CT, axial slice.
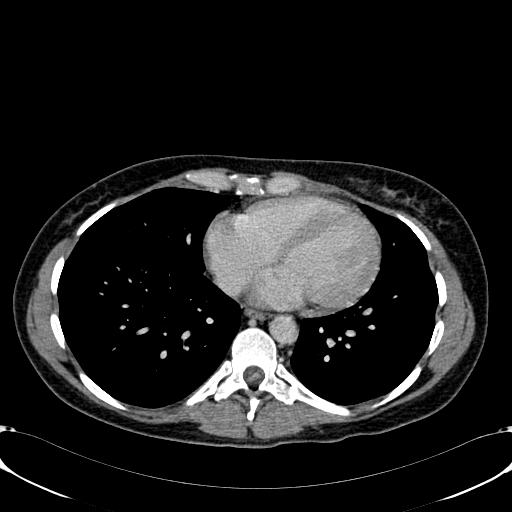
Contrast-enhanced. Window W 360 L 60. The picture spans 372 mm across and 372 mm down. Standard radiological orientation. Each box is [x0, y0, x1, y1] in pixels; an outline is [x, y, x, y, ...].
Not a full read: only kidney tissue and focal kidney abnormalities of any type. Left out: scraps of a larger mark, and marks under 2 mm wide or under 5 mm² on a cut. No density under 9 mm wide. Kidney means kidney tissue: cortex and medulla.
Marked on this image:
No kidney is on this slice, which lies about 6 cm above the level of the kidneys.